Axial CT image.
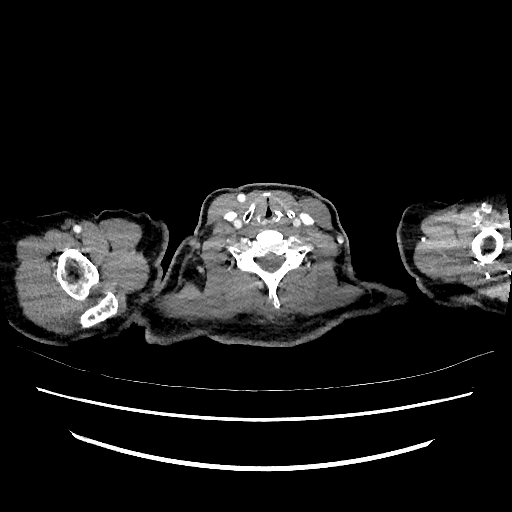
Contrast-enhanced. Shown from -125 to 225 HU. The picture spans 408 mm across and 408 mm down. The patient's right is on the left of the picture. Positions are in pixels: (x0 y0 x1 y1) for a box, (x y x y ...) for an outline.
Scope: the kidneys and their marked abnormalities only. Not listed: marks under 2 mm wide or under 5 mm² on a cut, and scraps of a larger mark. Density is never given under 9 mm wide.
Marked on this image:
No kidney is on this slice, which lies about 29 cm above the level of the kidneys.